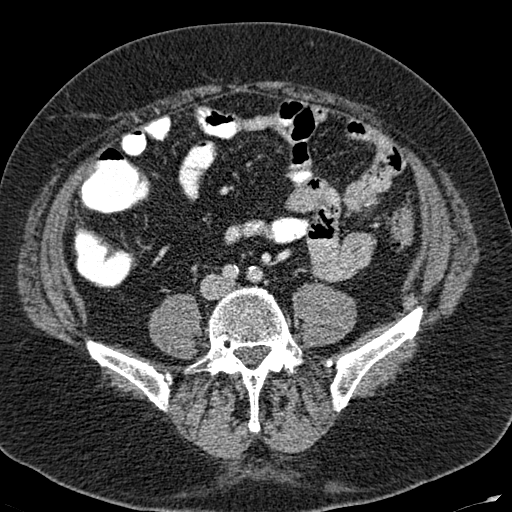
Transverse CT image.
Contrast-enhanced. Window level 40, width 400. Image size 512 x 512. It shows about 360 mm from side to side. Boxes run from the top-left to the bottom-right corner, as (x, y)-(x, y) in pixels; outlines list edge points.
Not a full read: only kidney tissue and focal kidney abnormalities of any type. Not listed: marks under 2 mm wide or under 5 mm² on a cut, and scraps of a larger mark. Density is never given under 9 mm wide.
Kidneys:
The slice lies below the level of the kidneys, by about 4 cm; no kidney tissue is cut.